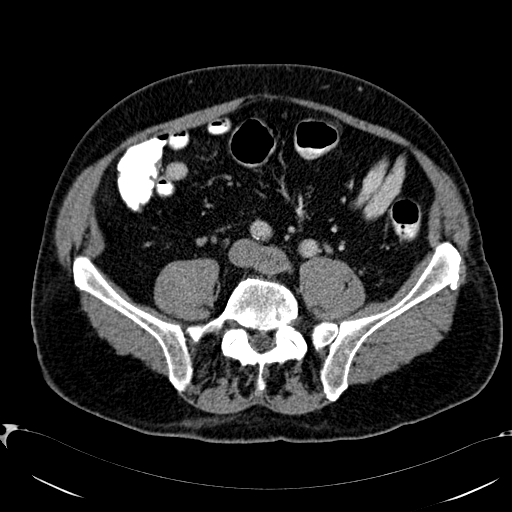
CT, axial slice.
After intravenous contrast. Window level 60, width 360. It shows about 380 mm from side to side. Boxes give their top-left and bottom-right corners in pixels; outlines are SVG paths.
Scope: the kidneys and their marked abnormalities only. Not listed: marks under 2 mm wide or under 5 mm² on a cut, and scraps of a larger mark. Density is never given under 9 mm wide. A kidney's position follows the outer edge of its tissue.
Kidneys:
This slice is roughly 6 cm below the level of the kidney and shows no kidney.